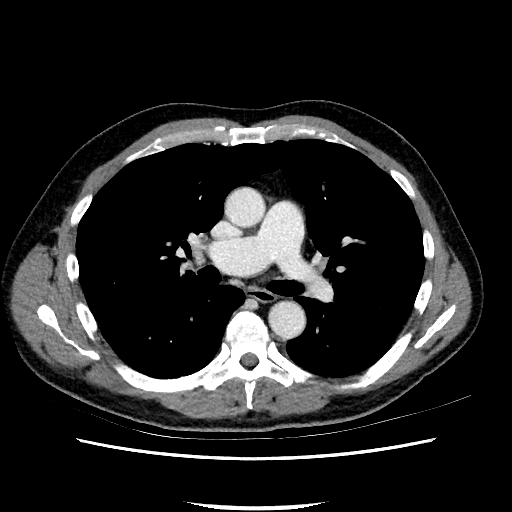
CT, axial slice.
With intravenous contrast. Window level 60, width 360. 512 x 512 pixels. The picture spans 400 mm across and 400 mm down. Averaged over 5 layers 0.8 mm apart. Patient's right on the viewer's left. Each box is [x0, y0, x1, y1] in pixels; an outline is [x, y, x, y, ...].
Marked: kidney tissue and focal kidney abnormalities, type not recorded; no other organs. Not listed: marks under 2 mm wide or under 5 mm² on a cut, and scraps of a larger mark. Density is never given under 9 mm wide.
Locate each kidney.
No kidney is on this slice, which lies about 15 cm above the level of the kidneys.
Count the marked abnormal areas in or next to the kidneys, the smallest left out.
None.